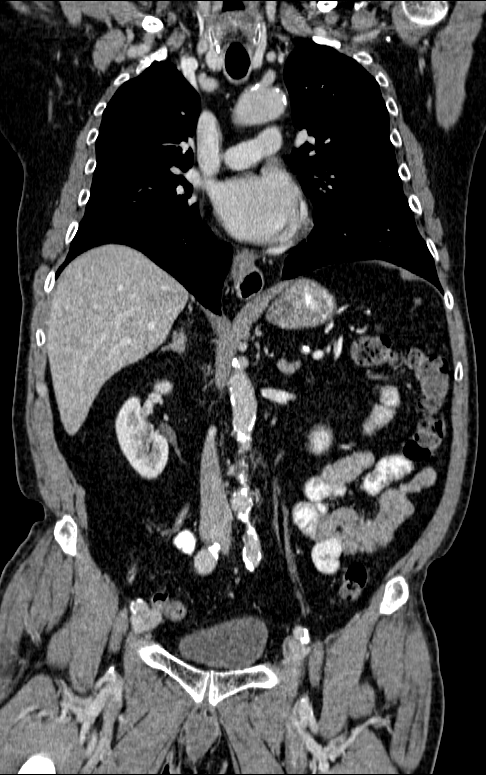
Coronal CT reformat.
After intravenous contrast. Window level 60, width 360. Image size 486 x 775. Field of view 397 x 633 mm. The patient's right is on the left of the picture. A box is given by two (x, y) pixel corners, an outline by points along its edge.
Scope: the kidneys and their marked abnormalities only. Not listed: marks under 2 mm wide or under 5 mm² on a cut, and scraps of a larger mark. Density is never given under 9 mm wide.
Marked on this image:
Right kidney tissue: in two parts, outline (132, 397) (138, 397) (140, 401) (140, 407) (143, 410) (142, 416) (151, 425) (151, 429) (167, 439) (167, 444) (169, 448) (167, 463) (161, 474) (154, 480) (145, 479) (132, 467) (126, 455) (123, 453) (121, 446) (118, 443) (116, 432) (116, 421) (118, 413) (123, 404) and outline (162, 380) (167, 380) (172, 386) (171, 391) (168, 395) (161, 395) (159, 393) (154, 393) (155, 391) (155, 384). Left kidney (307, 424)-(335, 456).
No focal abnormality is marked in either kidney on this image.